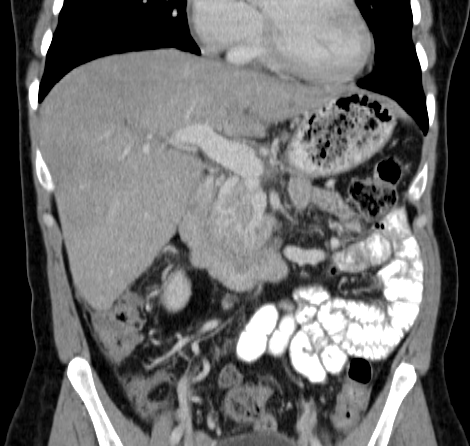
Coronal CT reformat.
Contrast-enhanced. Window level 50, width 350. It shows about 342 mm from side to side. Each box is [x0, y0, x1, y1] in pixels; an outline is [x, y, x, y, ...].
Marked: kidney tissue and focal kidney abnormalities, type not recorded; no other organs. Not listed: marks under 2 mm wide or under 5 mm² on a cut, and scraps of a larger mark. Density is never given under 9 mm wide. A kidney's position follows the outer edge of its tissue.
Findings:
The right renal parenchyma is at [161, 271, 193, 315]. The left kidney is not seen on this cut.
No abnormality is recorded in the right kidney on this cut.